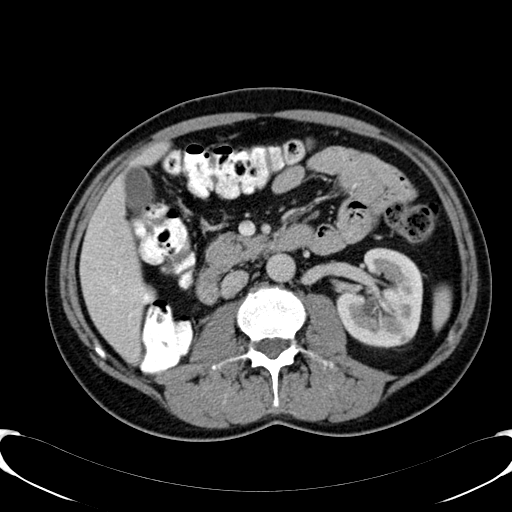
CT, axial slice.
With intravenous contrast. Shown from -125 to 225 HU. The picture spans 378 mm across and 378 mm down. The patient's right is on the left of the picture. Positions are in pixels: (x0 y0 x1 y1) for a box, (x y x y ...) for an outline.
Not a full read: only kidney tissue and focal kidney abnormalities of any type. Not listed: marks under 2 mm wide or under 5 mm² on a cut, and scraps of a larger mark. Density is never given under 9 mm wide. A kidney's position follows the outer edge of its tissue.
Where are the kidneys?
There is no right kidney. Left kidney (335 246 425 349), at the level of its interpolar region.
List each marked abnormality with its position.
Left renal focal lesion, at (400 335 406 344); only its edge is cut here.